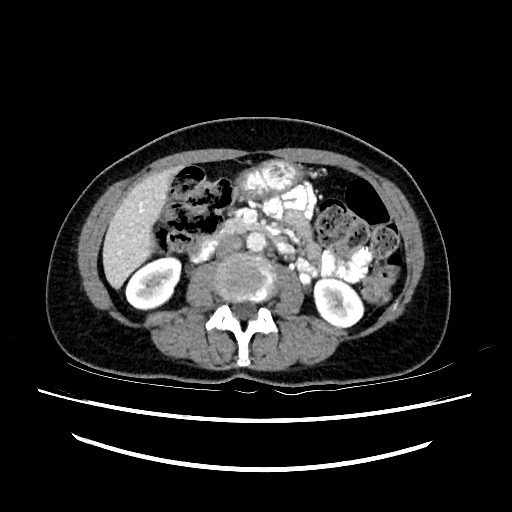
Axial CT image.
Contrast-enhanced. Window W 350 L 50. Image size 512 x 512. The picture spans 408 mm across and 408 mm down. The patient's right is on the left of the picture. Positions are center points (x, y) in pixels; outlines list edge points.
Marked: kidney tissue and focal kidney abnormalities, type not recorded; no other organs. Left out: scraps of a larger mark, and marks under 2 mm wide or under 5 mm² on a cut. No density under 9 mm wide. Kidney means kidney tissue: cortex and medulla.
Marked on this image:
Right kidney tissue: outline (162, 258) (175, 258) (181, 264) (179, 280) (173, 287) (174, 288) (172, 295) (169, 299) (153, 309) (139, 310) (133, 307) (126, 296) (126, 288) (130, 280) (147, 265); the slice crosses its lower pole. Left kidney tissue: outline (329, 278) (336, 279) (348, 285) (356, 293) (362, 302) (363, 314) (360, 321) (356, 324) (349, 327) (337, 327) (334, 326) (334, 324) (323, 319) (319, 314) (314, 297) (315, 285) (319, 280); the slice crosses its lower pole.
No abnormality is recorded in either kidney on this cut.